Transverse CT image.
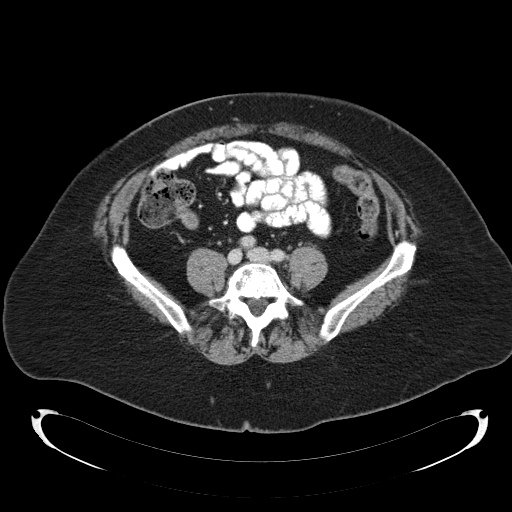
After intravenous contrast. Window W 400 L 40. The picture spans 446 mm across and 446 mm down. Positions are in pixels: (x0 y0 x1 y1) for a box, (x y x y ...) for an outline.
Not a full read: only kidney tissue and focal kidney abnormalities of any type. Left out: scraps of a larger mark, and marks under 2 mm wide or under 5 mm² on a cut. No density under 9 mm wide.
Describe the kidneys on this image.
This slice is about 3 cm below the level of the kidneys and shows no kidney.